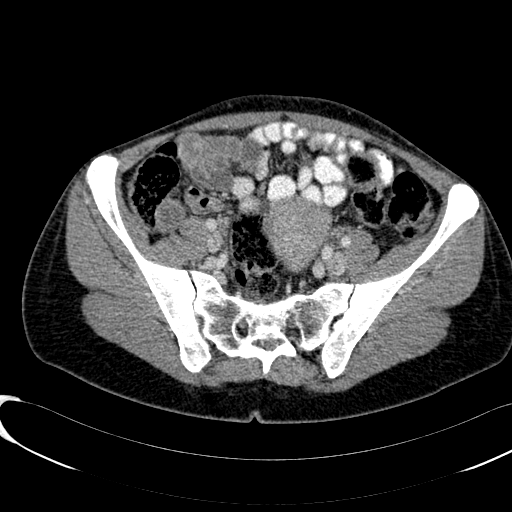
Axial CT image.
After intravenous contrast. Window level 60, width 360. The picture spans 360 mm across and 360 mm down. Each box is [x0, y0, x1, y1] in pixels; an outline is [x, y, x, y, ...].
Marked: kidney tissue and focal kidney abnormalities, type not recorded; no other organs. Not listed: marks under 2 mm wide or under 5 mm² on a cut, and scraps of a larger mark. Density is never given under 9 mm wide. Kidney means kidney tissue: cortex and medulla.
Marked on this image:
No kidney is on this slice, which lies about 8 cm below the level of the kidneys.